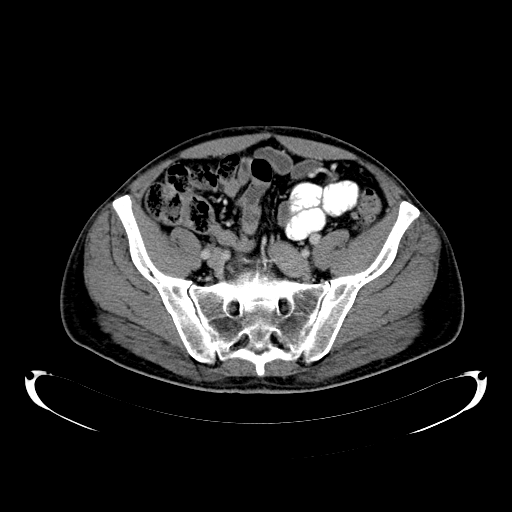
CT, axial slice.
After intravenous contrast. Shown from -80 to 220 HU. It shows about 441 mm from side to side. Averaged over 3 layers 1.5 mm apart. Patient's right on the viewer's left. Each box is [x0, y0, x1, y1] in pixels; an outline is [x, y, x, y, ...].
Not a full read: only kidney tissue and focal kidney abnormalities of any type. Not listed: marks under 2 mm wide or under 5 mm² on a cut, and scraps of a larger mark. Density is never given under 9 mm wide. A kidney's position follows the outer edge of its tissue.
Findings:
This slice is about 7 cm below the level of the kidneys and shows no kidney.